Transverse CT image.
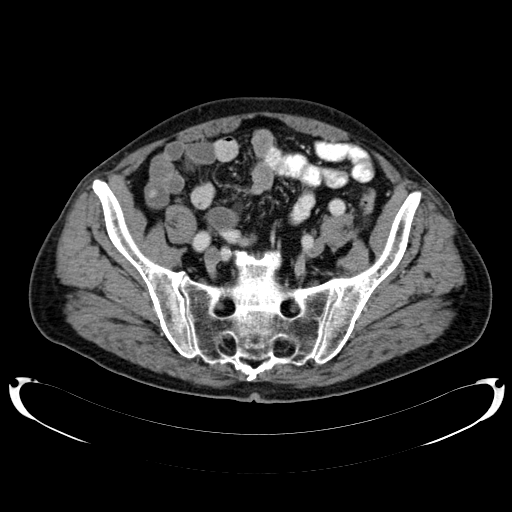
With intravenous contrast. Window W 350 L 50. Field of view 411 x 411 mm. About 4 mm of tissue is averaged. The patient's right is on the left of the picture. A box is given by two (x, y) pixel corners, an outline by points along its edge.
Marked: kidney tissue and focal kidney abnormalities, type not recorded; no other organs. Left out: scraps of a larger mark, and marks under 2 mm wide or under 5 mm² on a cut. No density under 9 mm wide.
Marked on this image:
The slice lies below the level of the kidneys, by about 8 cm; no kidney tissue is cut.